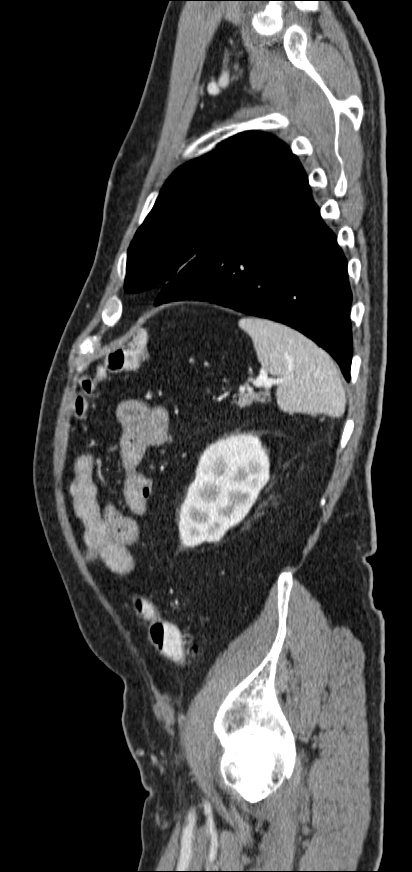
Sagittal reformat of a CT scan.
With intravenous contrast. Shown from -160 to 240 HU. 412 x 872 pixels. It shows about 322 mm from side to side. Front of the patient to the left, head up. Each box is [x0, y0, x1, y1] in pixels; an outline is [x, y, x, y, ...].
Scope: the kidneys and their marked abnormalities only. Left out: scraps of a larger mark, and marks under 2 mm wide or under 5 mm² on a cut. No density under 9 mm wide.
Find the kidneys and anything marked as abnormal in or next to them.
Left kidney [177, 432, 271, 549].
No focal abnormality is marked in the left kidney on this image.